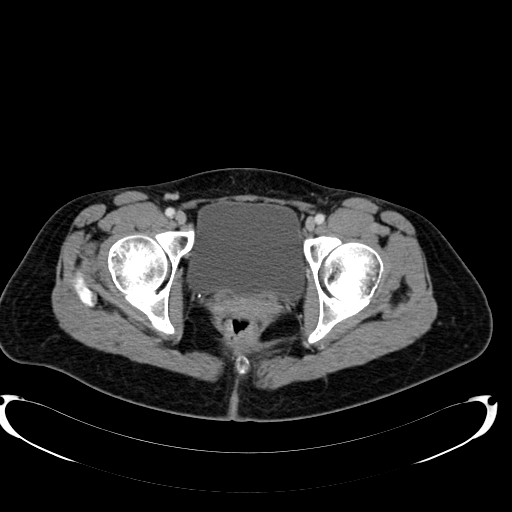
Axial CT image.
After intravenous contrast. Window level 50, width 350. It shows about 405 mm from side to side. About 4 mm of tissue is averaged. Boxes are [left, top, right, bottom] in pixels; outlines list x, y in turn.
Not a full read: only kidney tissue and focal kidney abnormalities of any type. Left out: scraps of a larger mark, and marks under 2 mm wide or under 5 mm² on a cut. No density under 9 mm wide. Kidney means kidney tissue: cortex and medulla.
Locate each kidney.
This slice is roughly 18 cm below the level of the kidney and shows no kidney.
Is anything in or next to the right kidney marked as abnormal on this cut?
No.
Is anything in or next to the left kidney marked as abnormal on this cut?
No.